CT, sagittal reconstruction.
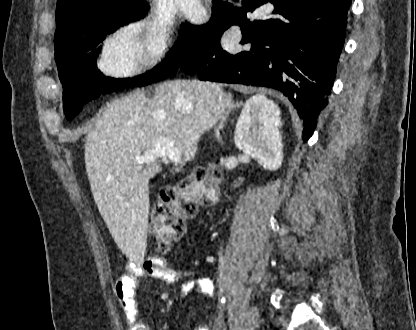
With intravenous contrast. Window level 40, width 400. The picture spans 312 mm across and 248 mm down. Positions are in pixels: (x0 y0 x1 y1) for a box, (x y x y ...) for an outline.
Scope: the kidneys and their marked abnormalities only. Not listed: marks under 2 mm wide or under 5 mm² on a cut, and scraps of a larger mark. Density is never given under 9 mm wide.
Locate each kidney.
The right renal parenchyma is at (233 93 285 172).
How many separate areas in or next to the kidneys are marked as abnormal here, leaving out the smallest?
None.
The right kidney shows no marked lesion here.